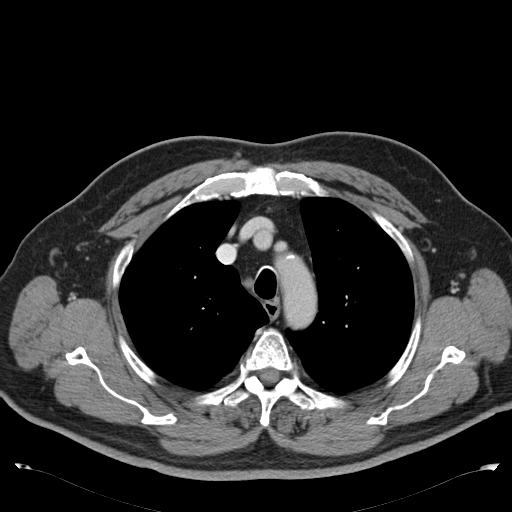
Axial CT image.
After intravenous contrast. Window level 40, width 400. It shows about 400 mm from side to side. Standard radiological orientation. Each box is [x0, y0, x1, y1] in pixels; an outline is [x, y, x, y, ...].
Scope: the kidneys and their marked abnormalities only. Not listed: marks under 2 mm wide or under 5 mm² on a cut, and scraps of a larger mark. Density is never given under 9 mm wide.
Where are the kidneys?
The slice lies above the level of the kidneys, by roughly 21 cm; no kidney tissue is cut.
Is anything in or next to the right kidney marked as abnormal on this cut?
No.
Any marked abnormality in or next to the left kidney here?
No.